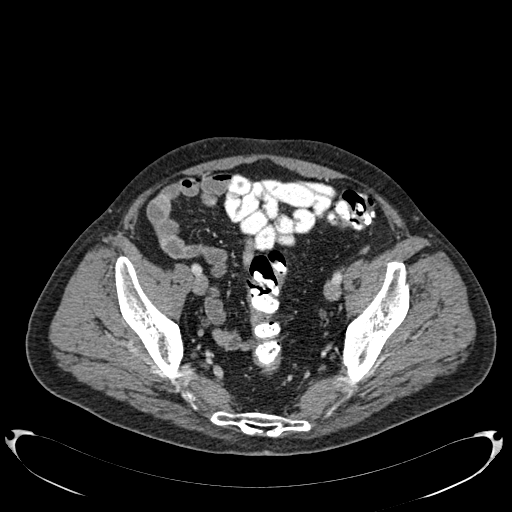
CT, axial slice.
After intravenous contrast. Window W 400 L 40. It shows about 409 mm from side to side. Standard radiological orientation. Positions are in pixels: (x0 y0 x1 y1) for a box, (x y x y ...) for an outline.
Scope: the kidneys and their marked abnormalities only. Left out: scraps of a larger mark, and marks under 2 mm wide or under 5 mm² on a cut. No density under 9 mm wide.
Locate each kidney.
No kidney is on this slice, which lies roughly 12 cm below the level of the kidneys.
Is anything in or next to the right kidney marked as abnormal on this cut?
No.
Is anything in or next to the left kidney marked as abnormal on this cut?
No.